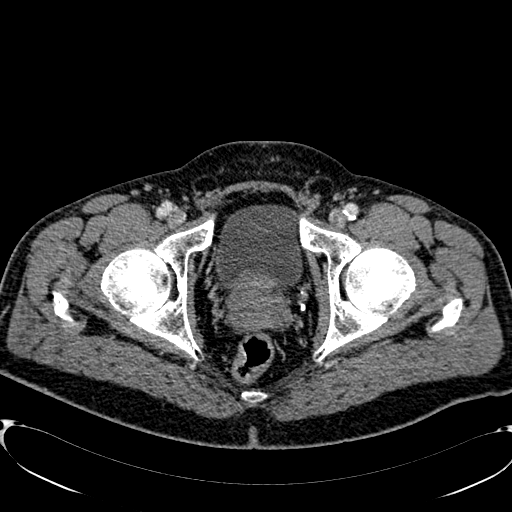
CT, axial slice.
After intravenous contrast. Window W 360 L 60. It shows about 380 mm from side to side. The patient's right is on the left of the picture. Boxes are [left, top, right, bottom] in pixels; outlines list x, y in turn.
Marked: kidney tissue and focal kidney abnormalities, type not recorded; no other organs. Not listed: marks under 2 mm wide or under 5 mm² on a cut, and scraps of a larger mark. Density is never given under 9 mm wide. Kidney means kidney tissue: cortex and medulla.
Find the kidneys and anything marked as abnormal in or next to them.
No kidney is on this slice, which lies about 18 cm below the level of the kidney.